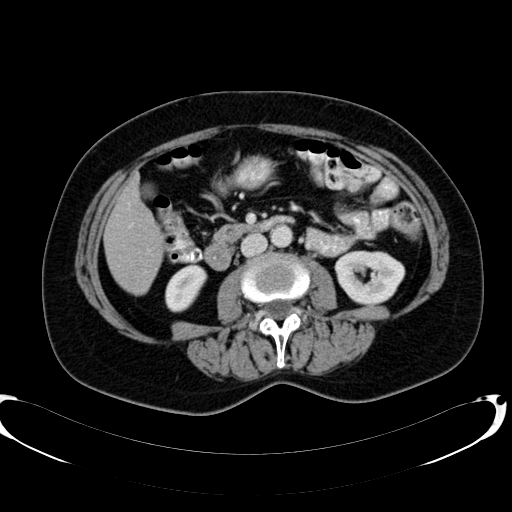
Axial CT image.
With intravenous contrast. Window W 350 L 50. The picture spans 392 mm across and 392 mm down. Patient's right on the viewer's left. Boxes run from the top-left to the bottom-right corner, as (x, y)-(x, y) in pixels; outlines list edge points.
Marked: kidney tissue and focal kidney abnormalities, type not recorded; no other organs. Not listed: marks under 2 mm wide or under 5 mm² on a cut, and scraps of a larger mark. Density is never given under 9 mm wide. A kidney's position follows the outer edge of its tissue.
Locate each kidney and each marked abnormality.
Right kidney (164, 263)-(208, 313), cut through its lower pole. Left kidney (334, 249)-(407, 308).
No focal abnormality is marked in either kidney on this image.